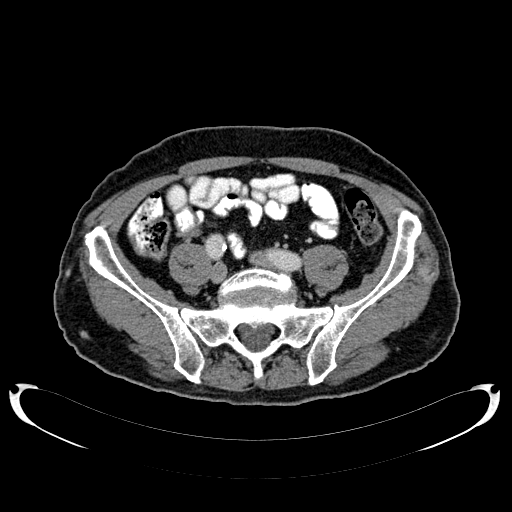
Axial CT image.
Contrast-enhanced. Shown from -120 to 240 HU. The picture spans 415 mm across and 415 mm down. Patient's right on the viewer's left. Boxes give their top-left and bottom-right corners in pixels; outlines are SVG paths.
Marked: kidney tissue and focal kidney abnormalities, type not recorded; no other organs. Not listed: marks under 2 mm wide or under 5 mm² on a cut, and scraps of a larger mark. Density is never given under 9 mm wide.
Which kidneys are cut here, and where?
The slice lies below the level of the kidneys, by roughly 7 cm; no kidney tissue is cut.
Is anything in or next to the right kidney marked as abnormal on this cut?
No.
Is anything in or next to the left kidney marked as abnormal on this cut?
No.